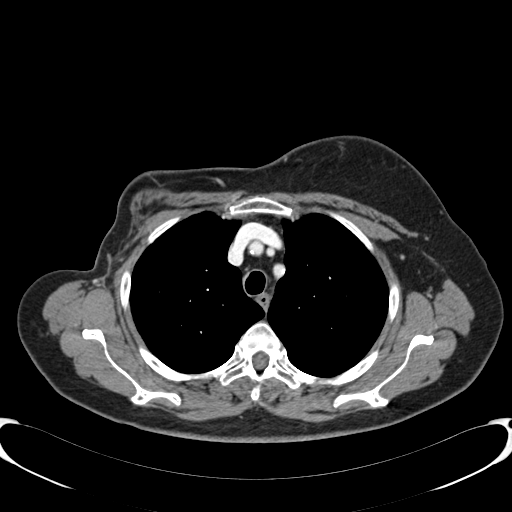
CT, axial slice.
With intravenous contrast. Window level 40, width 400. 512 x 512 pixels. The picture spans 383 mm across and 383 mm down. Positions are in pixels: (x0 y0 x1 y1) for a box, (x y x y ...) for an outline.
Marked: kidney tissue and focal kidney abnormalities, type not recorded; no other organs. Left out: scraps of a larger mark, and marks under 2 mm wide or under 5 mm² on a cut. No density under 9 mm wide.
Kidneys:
The slice lies above the level of the kidneys, by about 21 cm; no kidney tissue is cut.